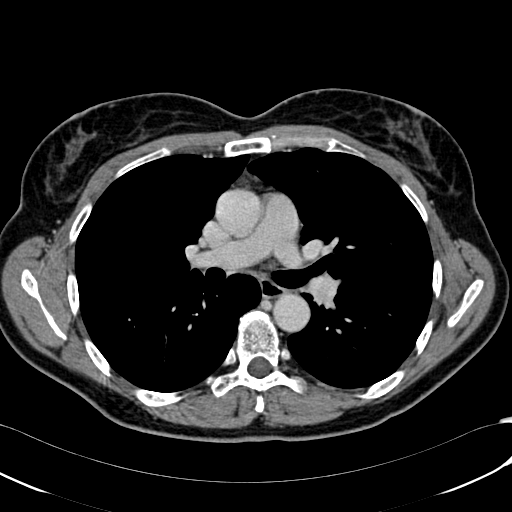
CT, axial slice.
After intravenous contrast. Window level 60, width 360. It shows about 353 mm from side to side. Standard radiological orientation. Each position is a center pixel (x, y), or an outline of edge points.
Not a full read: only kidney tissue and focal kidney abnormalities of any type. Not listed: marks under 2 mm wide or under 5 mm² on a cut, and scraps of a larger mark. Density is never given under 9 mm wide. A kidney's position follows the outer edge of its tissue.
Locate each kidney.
No kidney is on this slice, which lies about 15 cm above the level of the kidneys.
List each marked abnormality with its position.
None.